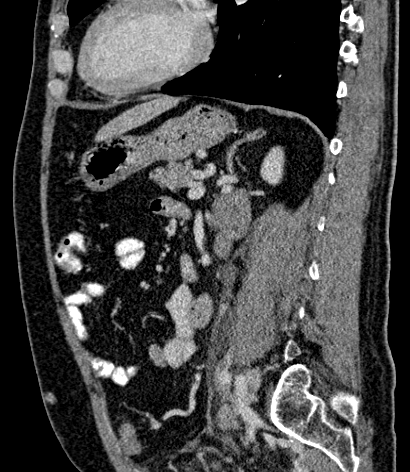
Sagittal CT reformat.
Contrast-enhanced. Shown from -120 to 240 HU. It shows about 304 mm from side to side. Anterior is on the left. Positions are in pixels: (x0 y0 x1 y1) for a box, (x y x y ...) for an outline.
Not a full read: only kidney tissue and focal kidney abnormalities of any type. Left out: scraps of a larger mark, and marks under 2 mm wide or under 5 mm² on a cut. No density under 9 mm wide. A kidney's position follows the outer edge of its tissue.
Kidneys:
Left kidney tissue: outline (274 146 280 146 284 150 284 155 285 156 284 177 277 185 270 185 262 180 261 165 266 154).
No focal abnormality is recorded in the left kidney on this cut.